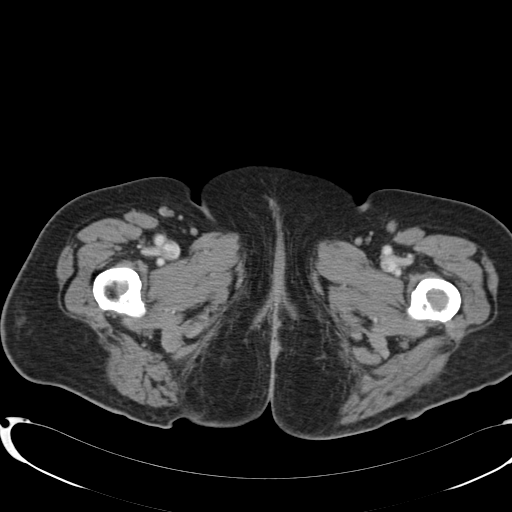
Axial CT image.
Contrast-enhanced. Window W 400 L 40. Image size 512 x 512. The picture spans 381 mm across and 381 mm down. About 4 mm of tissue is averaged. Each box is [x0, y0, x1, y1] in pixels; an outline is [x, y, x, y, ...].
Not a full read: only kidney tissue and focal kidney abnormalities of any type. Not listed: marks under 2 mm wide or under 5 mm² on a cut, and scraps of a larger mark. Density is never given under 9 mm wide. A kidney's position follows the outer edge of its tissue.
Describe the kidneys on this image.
No kidney is on this slice, which lies roughly 22 cm below the level of the kidneys.